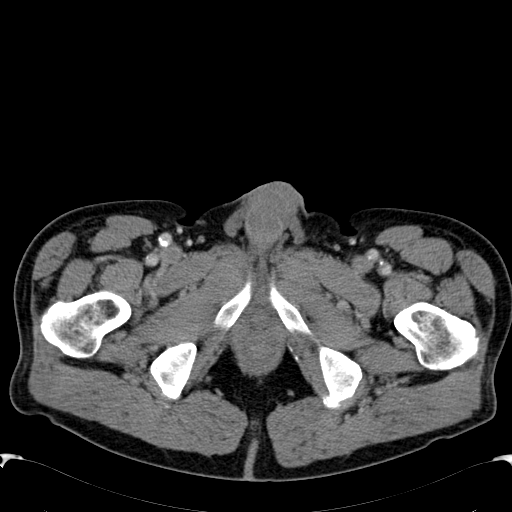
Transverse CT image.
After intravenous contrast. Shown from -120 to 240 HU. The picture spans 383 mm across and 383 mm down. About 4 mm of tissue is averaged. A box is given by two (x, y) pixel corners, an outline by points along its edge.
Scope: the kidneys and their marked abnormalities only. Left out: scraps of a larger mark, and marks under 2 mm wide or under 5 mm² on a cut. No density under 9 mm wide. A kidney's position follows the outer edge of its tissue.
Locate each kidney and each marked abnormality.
This slice is about 21 cm below the level of the kidneys and shows no kidney.